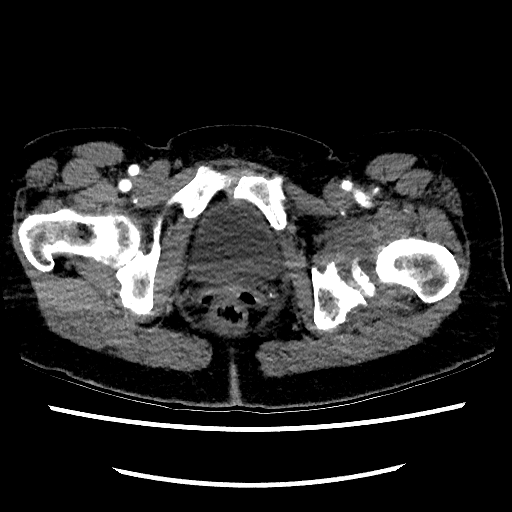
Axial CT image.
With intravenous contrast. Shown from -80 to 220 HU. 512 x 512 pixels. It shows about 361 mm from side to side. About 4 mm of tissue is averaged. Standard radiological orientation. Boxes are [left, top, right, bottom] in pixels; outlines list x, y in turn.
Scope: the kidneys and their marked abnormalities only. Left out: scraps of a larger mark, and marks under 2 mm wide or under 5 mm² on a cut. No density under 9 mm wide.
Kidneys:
The slice lies below the level of the kidneys, by roughly 16 cm; no kidney tissue is cut.